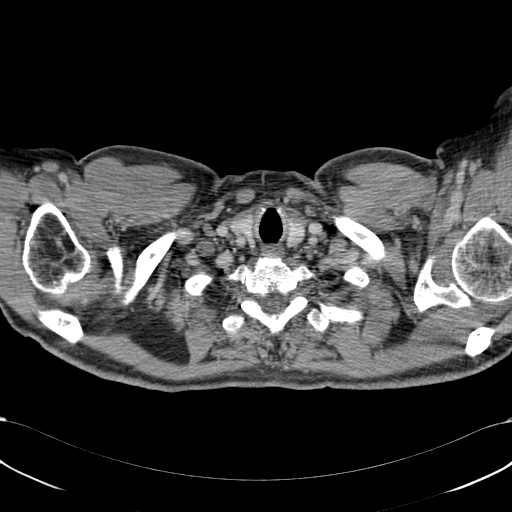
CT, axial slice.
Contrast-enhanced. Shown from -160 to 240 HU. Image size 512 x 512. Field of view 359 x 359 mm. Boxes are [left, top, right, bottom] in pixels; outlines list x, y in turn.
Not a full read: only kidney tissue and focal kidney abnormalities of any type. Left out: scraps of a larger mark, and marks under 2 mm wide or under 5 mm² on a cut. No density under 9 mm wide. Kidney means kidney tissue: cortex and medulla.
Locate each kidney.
No kidney is on this slice, which lies roughly 28 cm above the level of the kidneys.
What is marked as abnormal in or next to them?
None.